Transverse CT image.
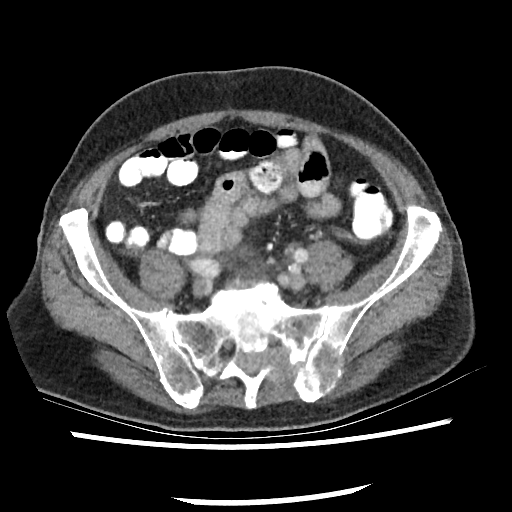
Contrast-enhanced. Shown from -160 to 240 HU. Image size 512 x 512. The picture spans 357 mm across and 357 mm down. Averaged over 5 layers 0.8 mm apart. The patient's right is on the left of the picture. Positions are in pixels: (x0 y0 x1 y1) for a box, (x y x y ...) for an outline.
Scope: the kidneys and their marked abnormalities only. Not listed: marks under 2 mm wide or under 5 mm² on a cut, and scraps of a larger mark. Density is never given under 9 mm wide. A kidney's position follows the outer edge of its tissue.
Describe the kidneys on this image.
This slice is roughly 3 cm below the level of the kidneys and shows no kidney.